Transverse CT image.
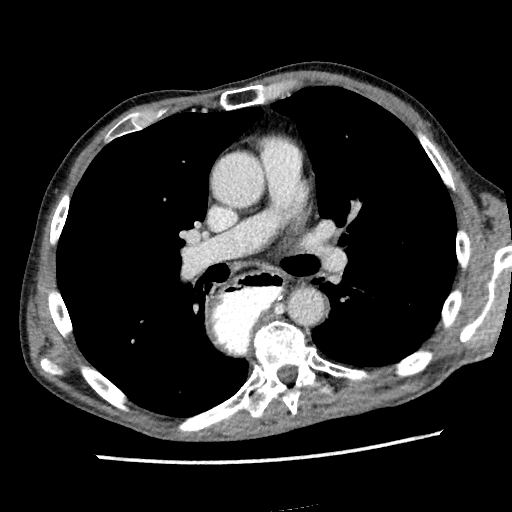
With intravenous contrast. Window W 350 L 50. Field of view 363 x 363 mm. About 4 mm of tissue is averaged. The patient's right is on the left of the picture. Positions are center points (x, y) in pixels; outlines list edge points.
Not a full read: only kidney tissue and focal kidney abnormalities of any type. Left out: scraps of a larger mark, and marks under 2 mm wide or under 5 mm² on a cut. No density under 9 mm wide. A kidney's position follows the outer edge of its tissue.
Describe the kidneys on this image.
This slice is about 10 cm above the level of the kidneys and shows no kidney.